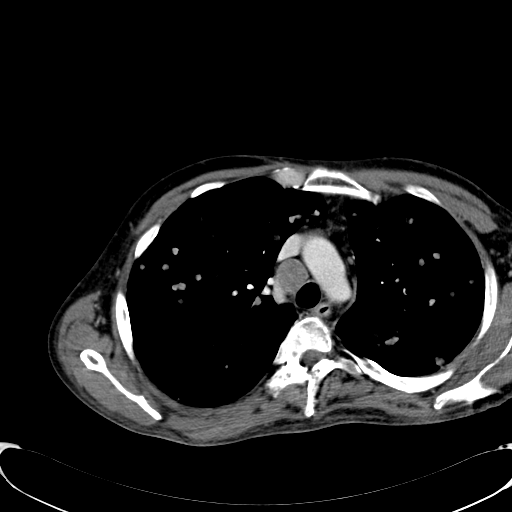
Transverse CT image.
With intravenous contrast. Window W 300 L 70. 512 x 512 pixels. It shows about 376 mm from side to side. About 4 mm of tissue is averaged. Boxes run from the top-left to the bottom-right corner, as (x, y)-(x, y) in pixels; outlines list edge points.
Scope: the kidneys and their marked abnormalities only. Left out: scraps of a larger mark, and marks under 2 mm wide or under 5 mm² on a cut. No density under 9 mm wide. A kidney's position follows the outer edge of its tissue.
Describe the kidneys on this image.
The slice lies above the level of the kidneys, by roughly 19 cm; no kidney tissue is cut.